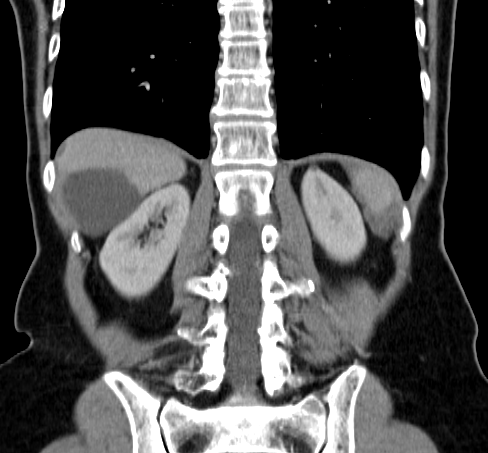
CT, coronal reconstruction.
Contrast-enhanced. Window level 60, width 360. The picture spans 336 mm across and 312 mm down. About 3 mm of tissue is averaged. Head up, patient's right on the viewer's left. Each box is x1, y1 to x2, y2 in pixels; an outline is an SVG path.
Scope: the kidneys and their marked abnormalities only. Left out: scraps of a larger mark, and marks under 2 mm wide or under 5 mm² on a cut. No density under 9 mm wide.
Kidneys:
Right kidney tissue: x1=98 y1=182 x2=192 y2=298. Left kidney tissue: x1=300 y1=168 x2=367 y2=263.
6 by 5 mm focal lesion of the left kidney, upper pole, at x1=308 y1=164 x2=319 y2=173.
No focal lesion is recorded in the right kidney on this cut.